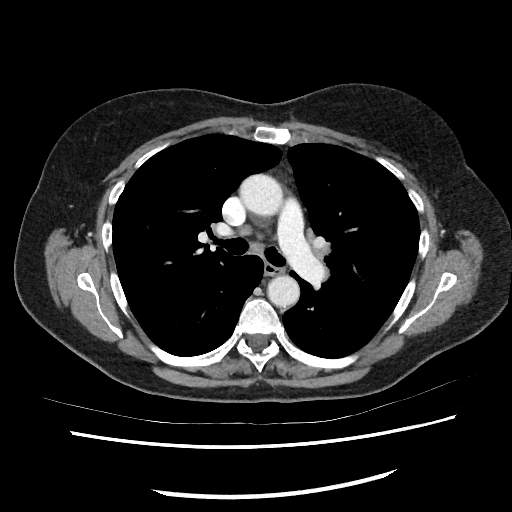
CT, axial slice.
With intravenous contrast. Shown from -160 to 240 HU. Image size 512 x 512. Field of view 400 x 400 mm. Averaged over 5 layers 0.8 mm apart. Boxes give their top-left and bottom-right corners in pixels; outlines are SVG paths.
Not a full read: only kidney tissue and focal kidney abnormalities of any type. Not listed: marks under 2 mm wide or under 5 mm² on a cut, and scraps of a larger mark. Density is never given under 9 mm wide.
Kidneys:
The slice lies above the level of the kidneys, by about 14 cm; no kidney tissue is cut.